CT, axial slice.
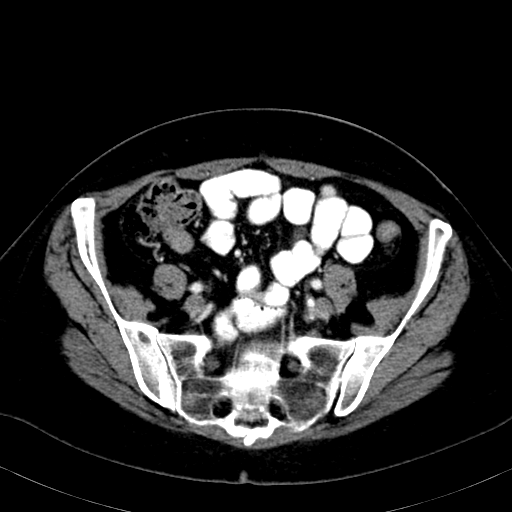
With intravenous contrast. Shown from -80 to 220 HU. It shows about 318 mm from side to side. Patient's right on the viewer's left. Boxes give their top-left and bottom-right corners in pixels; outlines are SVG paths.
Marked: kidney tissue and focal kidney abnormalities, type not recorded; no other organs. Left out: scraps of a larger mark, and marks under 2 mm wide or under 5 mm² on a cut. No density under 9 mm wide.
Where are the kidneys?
No kidney is on this slice, which lies roughly 10 cm below the level of the kidneys.
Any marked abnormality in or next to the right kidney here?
No.
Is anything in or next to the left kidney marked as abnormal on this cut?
No.